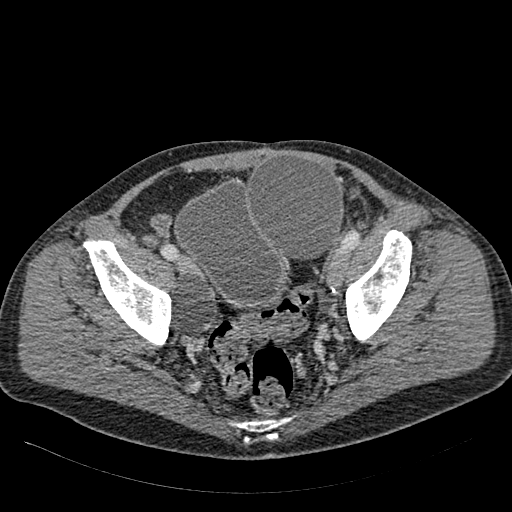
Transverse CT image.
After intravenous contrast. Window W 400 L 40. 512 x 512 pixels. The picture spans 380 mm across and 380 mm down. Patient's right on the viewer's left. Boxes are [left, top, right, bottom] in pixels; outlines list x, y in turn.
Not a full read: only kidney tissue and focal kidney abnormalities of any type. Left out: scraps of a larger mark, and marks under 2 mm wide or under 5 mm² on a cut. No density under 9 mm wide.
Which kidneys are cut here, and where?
The slice lies below the level of the kidneys, by about 12 cm; no kidney tissue is cut.
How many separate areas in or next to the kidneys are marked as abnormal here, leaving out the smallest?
None.